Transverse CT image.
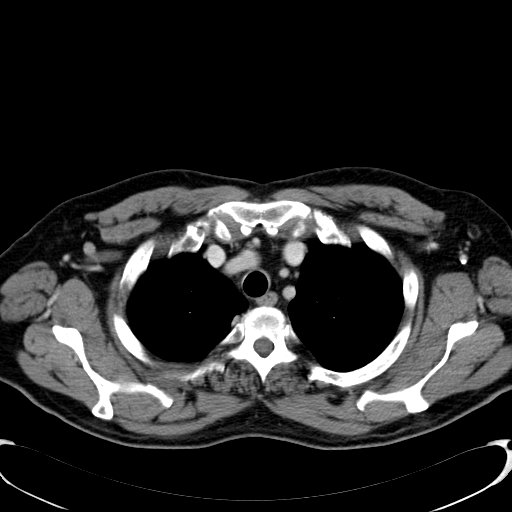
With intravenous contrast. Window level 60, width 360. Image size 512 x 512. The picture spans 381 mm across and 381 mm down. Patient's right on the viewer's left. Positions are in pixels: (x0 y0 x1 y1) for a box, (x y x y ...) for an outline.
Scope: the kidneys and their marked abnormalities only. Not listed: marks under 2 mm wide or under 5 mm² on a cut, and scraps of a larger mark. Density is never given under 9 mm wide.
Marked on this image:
No kidney is on this slice, which lies about 26 cm above the level of the kidneys.